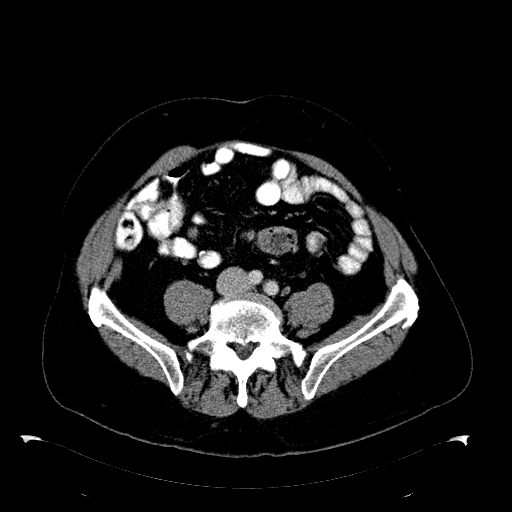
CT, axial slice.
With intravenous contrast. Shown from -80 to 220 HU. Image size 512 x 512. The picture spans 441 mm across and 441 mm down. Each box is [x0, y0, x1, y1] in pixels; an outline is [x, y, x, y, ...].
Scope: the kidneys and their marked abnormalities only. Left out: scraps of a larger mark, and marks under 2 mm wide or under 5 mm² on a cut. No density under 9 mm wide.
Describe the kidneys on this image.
The slice lies below the level of the kidneys, by roughly 6 cm; no kidney tissue is cut.